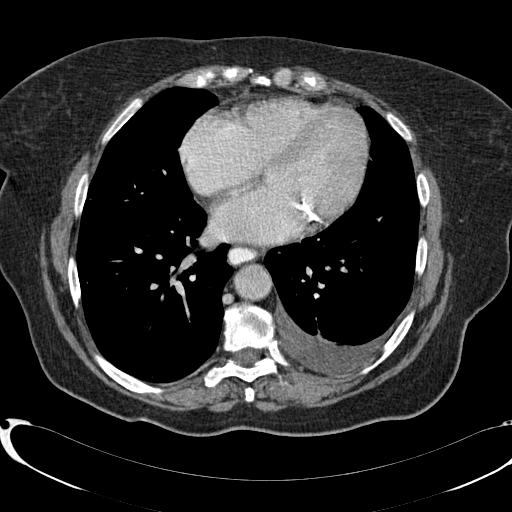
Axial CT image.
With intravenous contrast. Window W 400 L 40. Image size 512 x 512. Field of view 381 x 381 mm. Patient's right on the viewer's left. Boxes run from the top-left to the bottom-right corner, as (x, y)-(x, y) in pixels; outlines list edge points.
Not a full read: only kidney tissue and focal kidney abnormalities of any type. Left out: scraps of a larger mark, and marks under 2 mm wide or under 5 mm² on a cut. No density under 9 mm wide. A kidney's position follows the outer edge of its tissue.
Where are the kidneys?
This slice is about 8 cm above the level of the kidneys and shows no kidney.
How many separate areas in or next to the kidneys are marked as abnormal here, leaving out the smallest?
None.